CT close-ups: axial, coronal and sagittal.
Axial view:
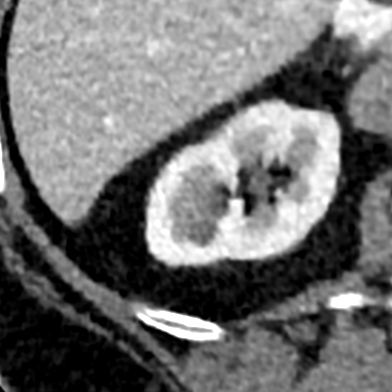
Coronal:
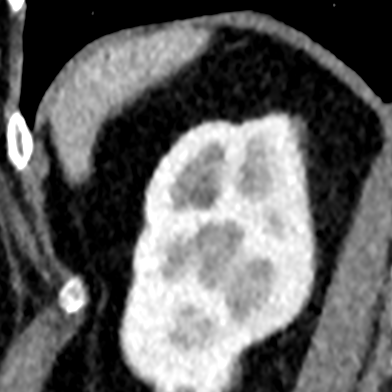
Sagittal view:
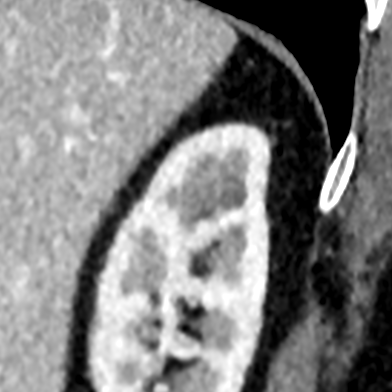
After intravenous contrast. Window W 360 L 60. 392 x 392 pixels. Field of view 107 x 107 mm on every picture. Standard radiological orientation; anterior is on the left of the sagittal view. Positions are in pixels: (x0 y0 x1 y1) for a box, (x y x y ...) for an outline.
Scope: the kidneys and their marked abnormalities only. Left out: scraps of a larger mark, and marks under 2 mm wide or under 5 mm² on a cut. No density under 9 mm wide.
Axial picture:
The right renal parenchyma is at (143 100 344 269).
- The right kidney has a focal lesion of 7 x 7 mm, posterolateral part, at (188 219 218 247).
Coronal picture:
Right kidney tissue: (118 112 320 391).
The right kidney has a focal lesion of 7 x 6 mm, at (188 185 218 210).
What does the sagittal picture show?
Right kidney tissue: (89 117 274 391) (cut off by the picture's edge).
7 x 6 mm focal lesion of the right kidney, posterior part, at (218 185 247 210).
Axial (188 219 218 247), coronal (188 185 218 210) and sagittal (218 185 247 210) show the same focal lesion: right kidney, posterolateral part, at the junction of the interpolar region and upper pole, transverse 7 mm, AP 7 mm, craniocaudal 6 mm.